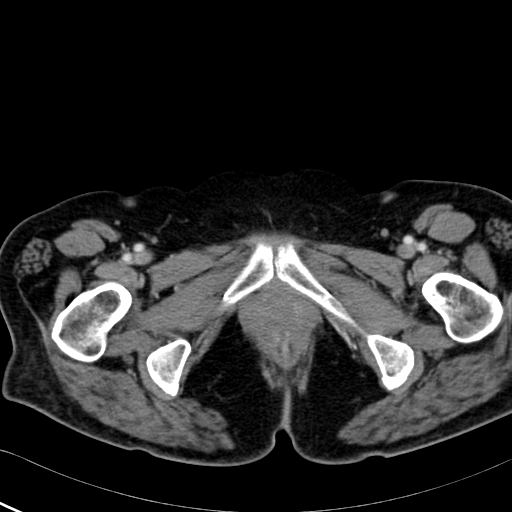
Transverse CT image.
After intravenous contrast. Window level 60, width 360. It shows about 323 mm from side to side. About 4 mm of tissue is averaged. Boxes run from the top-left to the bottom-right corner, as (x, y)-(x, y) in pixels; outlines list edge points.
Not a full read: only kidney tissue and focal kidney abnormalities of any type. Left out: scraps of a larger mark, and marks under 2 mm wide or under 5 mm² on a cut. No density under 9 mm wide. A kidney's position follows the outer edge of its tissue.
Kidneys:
This slice is roughly 19 cm below the level of the kidneys and shows no kidney.